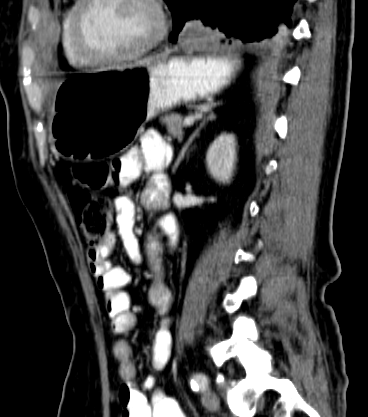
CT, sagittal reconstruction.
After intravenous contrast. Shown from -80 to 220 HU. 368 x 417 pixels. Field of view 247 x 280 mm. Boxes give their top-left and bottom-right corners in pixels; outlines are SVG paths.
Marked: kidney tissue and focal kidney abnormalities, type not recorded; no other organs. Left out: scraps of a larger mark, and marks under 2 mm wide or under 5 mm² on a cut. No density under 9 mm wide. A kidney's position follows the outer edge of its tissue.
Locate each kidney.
Left kidney tissue: x1=204 y1=132 x2=238 y2=185.
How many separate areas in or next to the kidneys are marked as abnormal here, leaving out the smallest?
None.
No focal abnormality is marked in the left kidney on this image.